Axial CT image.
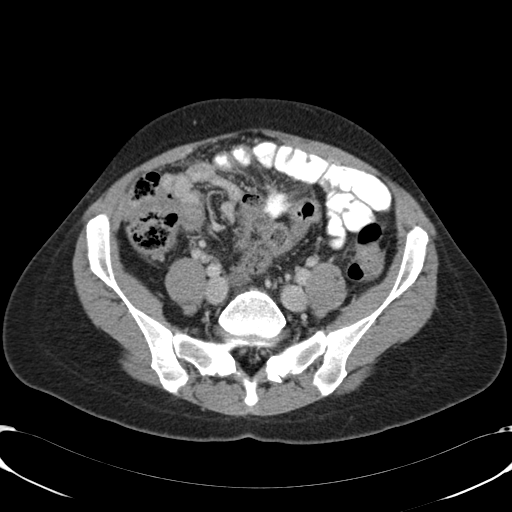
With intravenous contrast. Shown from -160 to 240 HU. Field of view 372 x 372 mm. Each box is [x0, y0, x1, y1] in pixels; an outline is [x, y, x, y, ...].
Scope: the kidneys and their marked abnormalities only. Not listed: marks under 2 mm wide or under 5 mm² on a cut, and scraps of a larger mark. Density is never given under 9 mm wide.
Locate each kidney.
No kidney is on this slice, which lies about 5 cm below the level of the kidneys.
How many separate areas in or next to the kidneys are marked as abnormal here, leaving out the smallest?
None.